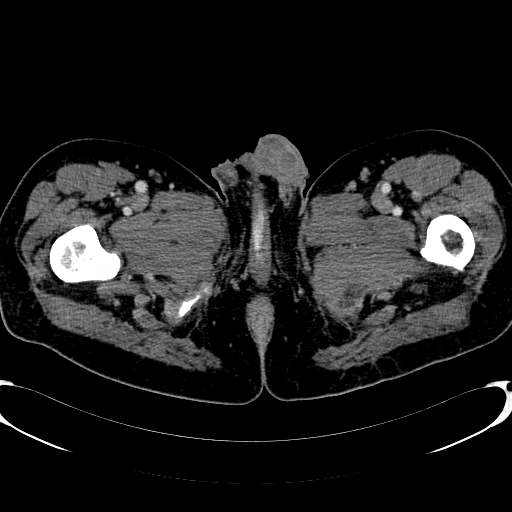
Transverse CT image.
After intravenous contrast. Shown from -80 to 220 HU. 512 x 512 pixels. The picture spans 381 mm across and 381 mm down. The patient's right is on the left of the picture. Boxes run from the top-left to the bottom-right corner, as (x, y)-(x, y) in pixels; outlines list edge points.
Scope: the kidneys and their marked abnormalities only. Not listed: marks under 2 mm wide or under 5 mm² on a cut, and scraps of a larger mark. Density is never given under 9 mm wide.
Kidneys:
No kidney is on this slice, which lies about 27 cm below the level of the kidneys.